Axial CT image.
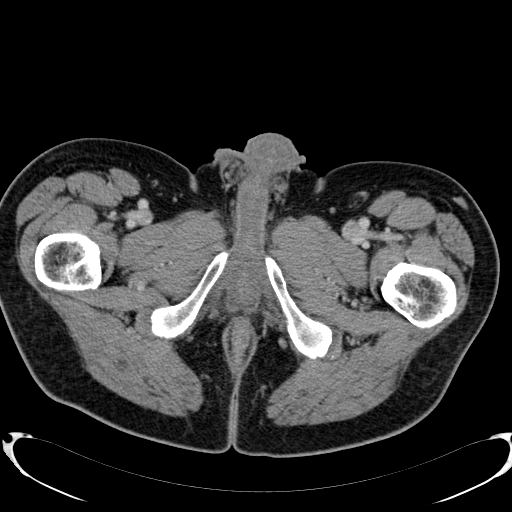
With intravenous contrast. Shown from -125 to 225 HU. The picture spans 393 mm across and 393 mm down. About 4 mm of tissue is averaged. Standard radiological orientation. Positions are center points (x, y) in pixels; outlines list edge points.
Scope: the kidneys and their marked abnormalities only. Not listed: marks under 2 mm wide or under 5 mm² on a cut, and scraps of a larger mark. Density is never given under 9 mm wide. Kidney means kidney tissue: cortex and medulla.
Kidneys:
No kidney is on this slice, which lies roughly 23 cm below the level of the kidneys.